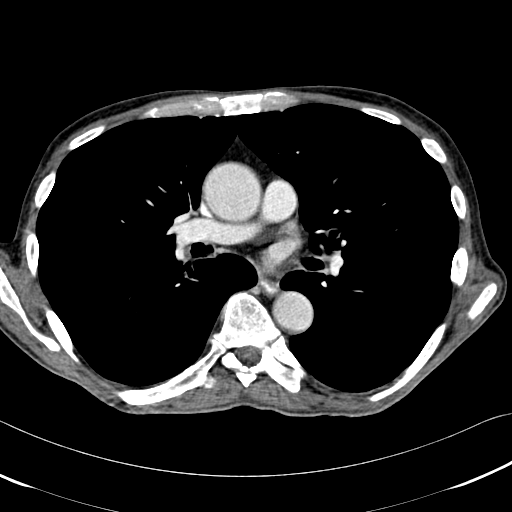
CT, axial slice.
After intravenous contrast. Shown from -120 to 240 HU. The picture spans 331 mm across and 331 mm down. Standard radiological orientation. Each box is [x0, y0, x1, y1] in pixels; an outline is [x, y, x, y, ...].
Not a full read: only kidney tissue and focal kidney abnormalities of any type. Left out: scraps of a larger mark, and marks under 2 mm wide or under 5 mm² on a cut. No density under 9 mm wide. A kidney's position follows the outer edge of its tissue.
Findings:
The slice lies above the level of the kidneys, by roughly 11 cm; no kidney tissue is cut.